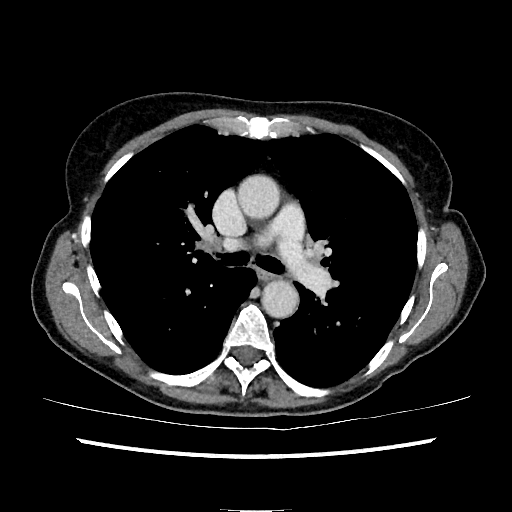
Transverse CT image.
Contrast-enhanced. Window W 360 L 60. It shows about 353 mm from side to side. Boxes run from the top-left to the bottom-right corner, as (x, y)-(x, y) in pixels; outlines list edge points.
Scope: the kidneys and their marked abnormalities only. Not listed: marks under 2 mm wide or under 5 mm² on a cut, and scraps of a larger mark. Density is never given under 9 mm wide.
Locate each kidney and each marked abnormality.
No kidney is on this slice, which lies roughly 15 cm above the level of the kidneys.